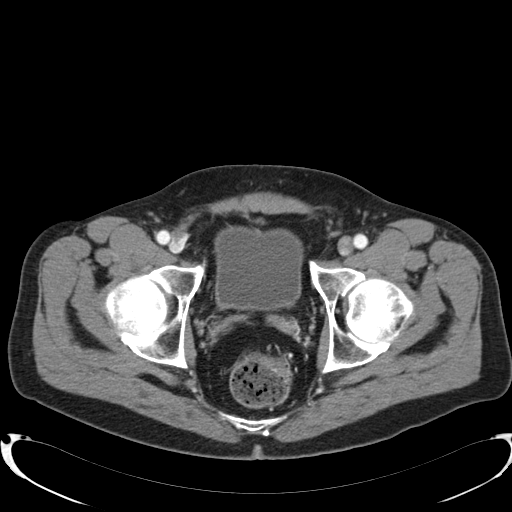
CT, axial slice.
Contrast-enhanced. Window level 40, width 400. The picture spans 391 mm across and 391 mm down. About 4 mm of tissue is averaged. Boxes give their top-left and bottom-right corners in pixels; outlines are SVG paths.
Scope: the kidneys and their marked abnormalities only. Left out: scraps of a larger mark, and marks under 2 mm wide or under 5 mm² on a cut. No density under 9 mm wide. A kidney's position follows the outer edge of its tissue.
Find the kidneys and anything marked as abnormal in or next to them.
The slice lies below the level of the kidney, by about 15 cm; no kidney tissue is cut.